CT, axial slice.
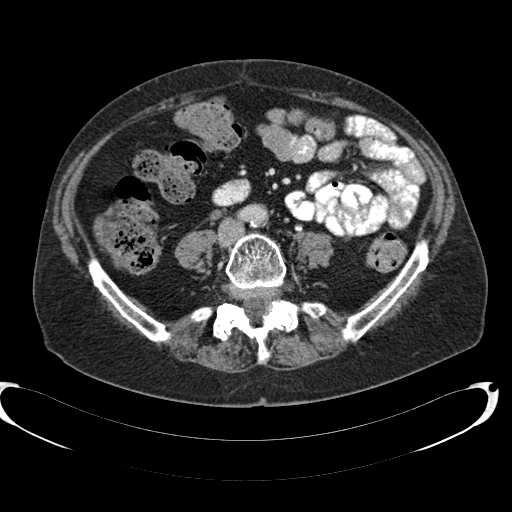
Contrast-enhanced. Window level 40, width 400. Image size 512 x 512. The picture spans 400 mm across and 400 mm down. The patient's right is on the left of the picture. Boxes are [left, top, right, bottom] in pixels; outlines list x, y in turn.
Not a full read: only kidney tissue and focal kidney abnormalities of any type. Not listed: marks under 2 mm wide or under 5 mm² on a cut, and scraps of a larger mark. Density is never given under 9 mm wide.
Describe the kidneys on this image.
The slice lies below the level of the kidneys, by less than 3 cm; no kidney tissue is cut.